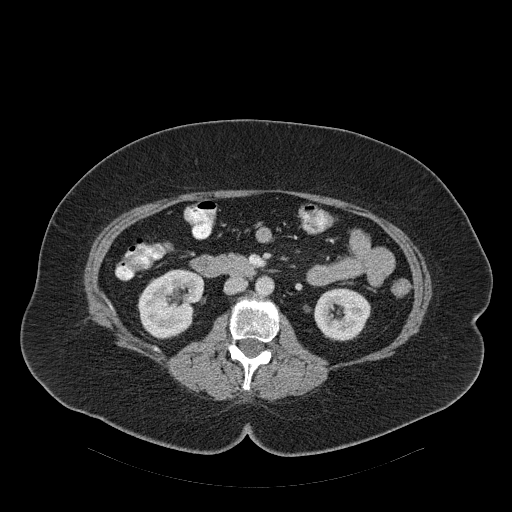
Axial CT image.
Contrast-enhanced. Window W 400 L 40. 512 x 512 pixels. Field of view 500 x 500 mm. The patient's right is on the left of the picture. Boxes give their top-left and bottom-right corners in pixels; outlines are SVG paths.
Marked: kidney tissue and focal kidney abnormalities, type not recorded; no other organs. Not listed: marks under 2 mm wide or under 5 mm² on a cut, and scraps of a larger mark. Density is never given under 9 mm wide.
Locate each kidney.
Right kidney tissue: x1=137 y1=268 x2=206 y2=339. Left kidney x1=313 y1=287 x2=372 y2=342; the slice crosses its lower pole.
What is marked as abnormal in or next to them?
No focal abnormality is marked in either kidney on this image.